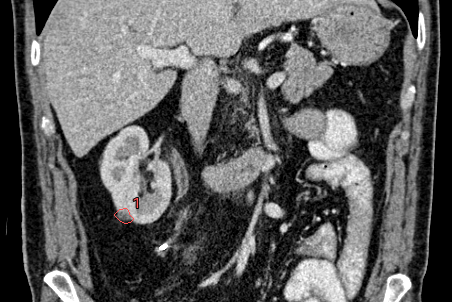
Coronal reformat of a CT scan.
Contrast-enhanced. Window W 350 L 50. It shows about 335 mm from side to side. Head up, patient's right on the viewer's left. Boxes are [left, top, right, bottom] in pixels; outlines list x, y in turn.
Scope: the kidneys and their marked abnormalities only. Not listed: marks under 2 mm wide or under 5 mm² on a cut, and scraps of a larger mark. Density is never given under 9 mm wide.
Right kidney tissue: outline [132, 125, 140, 126, 145, 131, 149, 142, 148, 154, 146, 159, 140, 164, 138, 167, 140, 169, 142, 176, 140, 195, 142, 197, 146, 193, 152, 191, 152, 183, 156, 176, 156, 165, 159, 162, 163, 162, 166, 165, 168, 165, 172, 178, 171, 197, 167, 208, 159, 219, 149, 224, 137, 224, 133, 222, 132, 219, 127, 215, 128, 213, 126, 210, 117, 212, 113, 198, 110, 192, 105, 187, 105, 185, 102, 183, 101, 178, 101, 159, 107, 144, 111, 138, 119, 133, 123, 128]. No left kidney on this image.
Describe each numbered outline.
1. 12 mm lesion of the right kidney, lateral lower third.
Marked but not outlined on the picture:
Right renal lesion, at [123, 156, 129, 161]; only its edge is cut here.